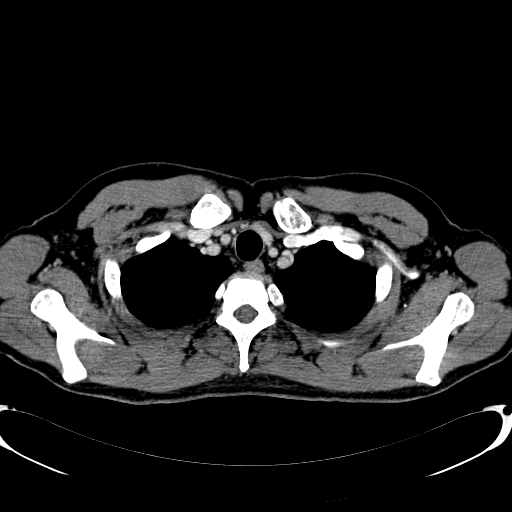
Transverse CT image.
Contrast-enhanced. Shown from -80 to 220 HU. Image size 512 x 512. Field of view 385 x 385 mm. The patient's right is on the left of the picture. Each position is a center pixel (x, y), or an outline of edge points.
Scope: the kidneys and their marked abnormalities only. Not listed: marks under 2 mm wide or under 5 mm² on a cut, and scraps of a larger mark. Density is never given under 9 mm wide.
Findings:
No kidney is on this slice, which lies about 29 cm above the level of the kidneys.